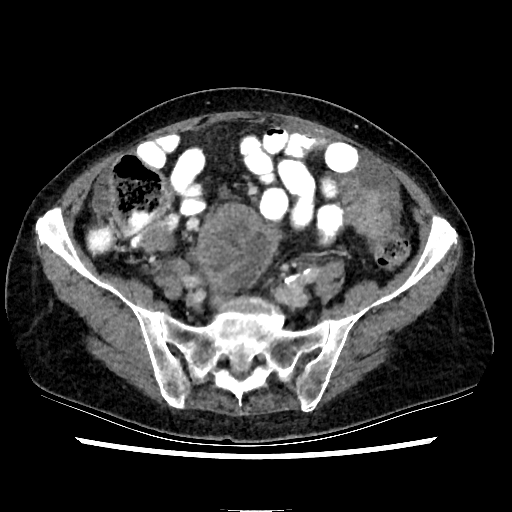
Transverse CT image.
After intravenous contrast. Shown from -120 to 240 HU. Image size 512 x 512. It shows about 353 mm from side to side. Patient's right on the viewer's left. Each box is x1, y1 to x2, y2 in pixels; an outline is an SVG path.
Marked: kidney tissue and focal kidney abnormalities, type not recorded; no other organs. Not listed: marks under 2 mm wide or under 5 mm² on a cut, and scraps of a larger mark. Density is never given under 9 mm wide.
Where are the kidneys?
This slice is roughly 6 cm below the level of the kidneys and shows no kidney.
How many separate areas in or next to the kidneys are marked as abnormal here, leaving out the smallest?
None.